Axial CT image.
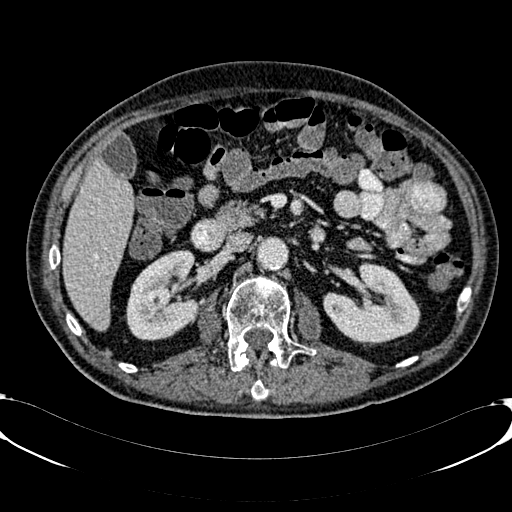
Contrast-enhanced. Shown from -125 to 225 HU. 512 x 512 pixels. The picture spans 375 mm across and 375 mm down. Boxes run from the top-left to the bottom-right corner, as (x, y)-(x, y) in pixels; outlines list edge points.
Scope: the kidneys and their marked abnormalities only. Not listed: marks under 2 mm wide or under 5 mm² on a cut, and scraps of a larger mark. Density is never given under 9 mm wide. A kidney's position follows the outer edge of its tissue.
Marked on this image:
The right renal parenchyma is at (125, 248)-(199, 342), at the level of its mid portion. The left renal parenchyma is at (321, 262)-(422, 346); the slice crosses its mid portion.
No focal abnormality is marked in either kidney on this image.